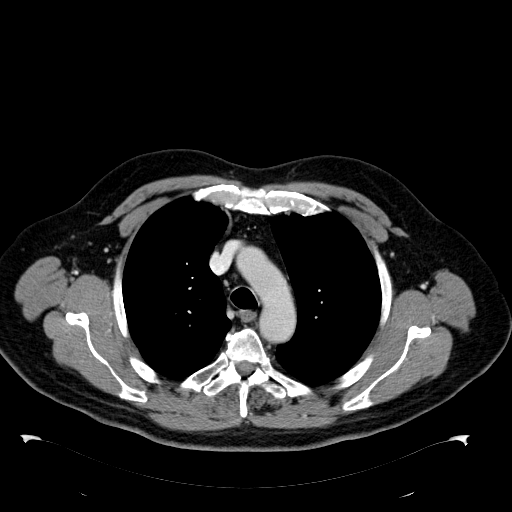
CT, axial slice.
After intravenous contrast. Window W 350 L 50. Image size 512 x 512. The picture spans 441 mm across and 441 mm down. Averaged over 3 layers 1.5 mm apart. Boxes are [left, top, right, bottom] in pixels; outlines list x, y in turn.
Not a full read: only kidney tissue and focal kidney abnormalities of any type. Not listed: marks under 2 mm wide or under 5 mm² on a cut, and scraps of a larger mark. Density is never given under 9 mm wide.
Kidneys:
This slice is roughly 18 cm above the level of the kidneys and shows no kidney.